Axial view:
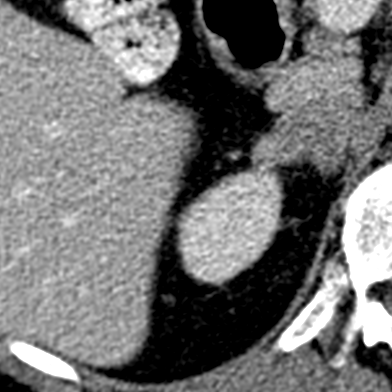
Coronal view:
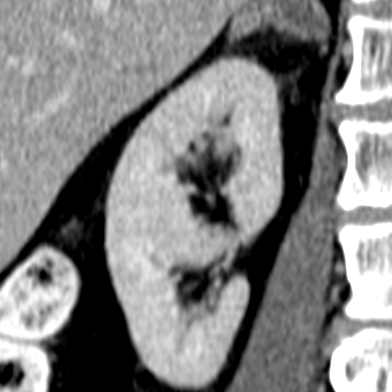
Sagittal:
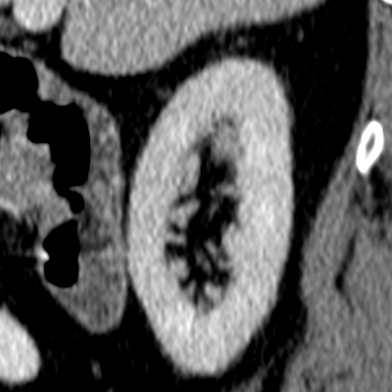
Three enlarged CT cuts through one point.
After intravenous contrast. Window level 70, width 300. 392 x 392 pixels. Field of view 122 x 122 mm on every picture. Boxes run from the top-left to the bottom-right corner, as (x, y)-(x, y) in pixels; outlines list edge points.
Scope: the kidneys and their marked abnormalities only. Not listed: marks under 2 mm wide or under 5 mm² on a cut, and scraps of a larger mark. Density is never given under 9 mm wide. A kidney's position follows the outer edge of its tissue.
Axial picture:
The right renal parenchyma is at (179, 170)-(283, 282), at the level of its upper pole.
The right kidney shows no marked focal abnormality here.
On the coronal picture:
The right renal parenchyma is at (101, 51)-(285, 391).
No focal abnormality is recorded in the right kidney on this cut.
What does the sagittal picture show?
Right kidney tissue: (125, 53)-(295, 377).
No focal abnormality is marked in the right kidney on this image.